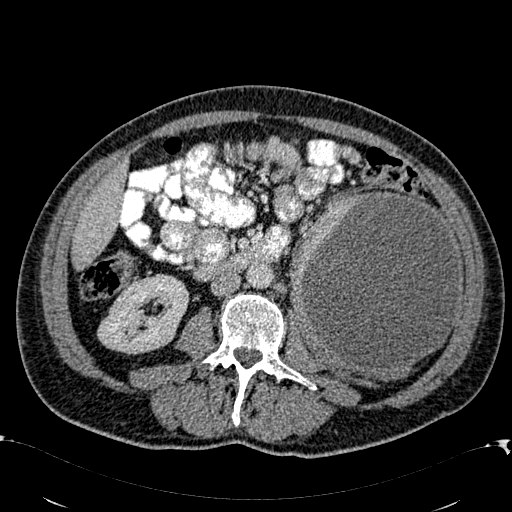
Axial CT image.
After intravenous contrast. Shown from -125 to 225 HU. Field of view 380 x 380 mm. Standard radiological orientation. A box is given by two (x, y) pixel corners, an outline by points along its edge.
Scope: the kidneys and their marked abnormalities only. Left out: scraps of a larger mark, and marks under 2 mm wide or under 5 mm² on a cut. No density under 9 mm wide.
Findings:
Right kidney tissue: outline (159, 275) (168, 275) (174, 277) (184, 286) (186, 290) (187, 289) (188, 293) (188, 303) (185, 313) (182, 316) (172, 339) (167, 344) (156, 349) (149, 350) (147, 352) (131, 353) (116, 348) (110, 348) (103, 341) (101, 343) (101, 340) (101, 339) (99, 341) (98, 337) (98, 329) (109, 314) (113, 303) (117, 297) (131, 284) (141, 280) (152, 278) (152, 276). Left kidney tissue: outline (369, 192) (373, 193) (359, 198) (345, 211) (342, 216) (329, 229) (309, 257) (306, 264) (304, 276) (302, 278) (303, 300) (317, 337) (337, 362) (367, 374) (378, 376) (396, 376) (392, 379) (363, 378) (336, 369) (322, 360) (313, 351) (302, 333) (293, 304) (290, 289) (291, 271) (294, 266) (297, 251) (306, 232) (319, 212) (324, 206) (332, 201).
136 x 118 mm focal abnormality of the left kidney, outline (375, 193) (409, 195) (421, 201) (438, 213) (450, 226) (452, 234) (459, 248) (459, 253) (462, 260) (461, 301) (458, 307) (457, 315) (453, 323) (453, 328) (451, 329) (448, 337) (438, 351) (425, 358) (414, 367) (402, 373) (392, 376) (377, 376) (366, 374) (336, 362) (317, 338) (303, 301) (302, 277) (304, 275) (307, 260) (316, 245) (329, 228) (355, 200) (363, 196); average density 15 HU, hypodense to the adjacent parenchyma (65 HU).
No focal abnormality is marked in the right kidney on this image.